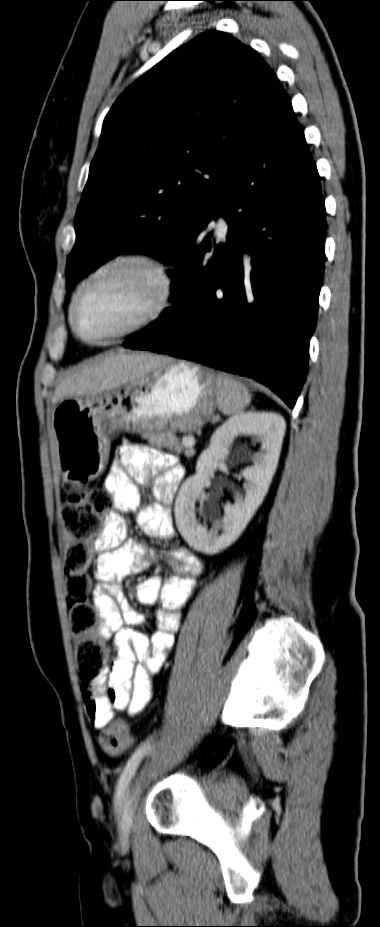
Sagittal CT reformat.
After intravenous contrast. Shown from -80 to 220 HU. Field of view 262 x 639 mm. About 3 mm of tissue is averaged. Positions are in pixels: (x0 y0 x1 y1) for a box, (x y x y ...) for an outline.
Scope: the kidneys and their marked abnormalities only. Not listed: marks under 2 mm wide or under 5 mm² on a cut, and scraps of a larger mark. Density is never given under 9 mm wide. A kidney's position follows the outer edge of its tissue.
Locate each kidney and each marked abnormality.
Left kidney tissue: (172 410 288 557).
No focal abnormality is marked in the left kidney on this image.